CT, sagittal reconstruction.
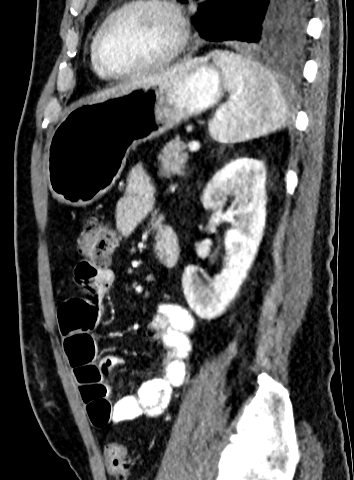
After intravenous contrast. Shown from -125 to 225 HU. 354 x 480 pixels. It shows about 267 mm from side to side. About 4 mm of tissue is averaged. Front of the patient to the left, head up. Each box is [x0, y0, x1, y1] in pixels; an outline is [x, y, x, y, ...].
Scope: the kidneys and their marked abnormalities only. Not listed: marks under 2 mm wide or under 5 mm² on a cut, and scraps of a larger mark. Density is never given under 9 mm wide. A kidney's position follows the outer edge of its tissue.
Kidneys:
Left kidney tissue: [180, 156, 268, 321].
No lesion is recorded in the left kidney on this cut.